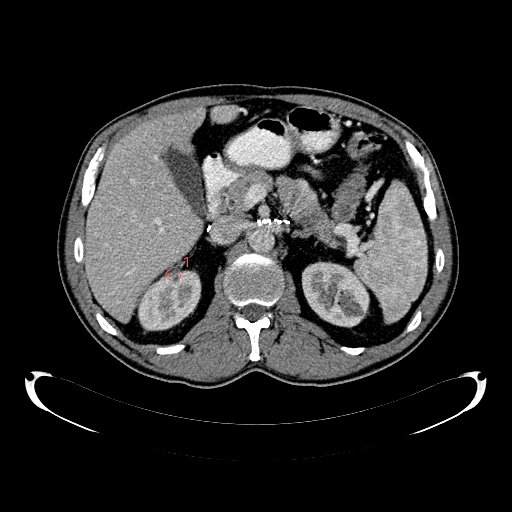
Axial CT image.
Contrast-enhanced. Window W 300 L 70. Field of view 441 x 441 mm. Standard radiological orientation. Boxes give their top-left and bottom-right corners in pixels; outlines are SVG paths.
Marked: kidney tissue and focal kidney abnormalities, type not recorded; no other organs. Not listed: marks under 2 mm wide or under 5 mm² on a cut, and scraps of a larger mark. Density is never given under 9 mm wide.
Right kidney tissue: outline M183 271H195L200 276L201 296L196 308L180 323L174 325L170 329L149 331L145 330L139 322L138 311L140 303L142 302V298L147 289L153 283H155L160 277L166 275L174 282L179 277L178 272Z; the slice crosses its upper pole. Left kidney tissue: outline M316 262H332L333 264L344 266L353 272L365 286L369 296V307L366 317L358 325L346 327L332 324L318 316V314L313 311L310 307L303 291L302 273L305 268L312 264H315Z, cut through its upper pole.
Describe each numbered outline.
1. The right kidney has an abnormality of 1.1 x 1.0 cm, anterior part, mean about 70 HU, lower than the kidney tissue beside it (about 120 HU).